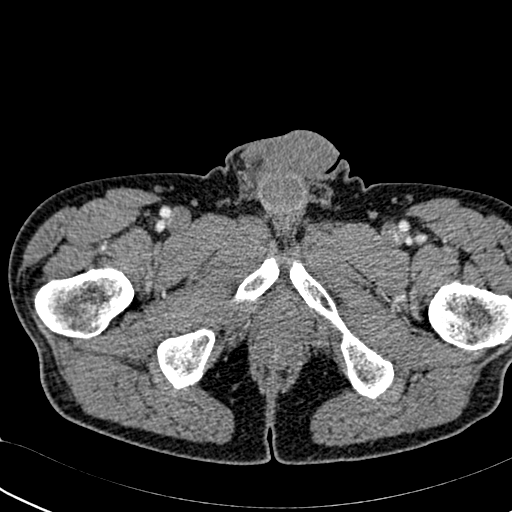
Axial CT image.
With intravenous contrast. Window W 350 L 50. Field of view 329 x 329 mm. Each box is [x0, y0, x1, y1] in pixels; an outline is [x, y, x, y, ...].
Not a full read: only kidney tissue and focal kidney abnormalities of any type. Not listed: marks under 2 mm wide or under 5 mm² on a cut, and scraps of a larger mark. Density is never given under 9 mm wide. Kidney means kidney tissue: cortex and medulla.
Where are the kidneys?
No kidney is on this slice, which lies about 23 cm below the level of the kidney.
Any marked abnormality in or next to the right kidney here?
No.
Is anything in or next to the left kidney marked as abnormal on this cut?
No.